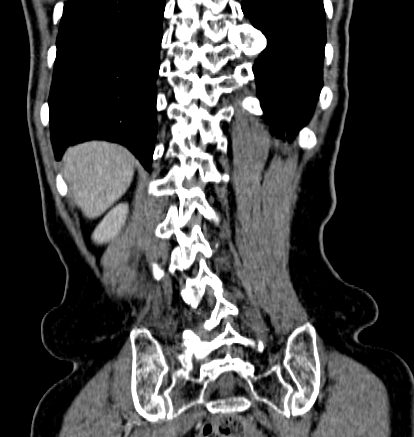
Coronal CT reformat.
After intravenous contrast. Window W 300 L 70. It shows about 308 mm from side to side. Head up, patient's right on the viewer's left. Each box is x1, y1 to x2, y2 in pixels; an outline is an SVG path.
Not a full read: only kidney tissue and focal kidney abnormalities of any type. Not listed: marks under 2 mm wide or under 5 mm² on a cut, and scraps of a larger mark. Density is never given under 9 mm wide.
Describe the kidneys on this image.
Right kidney tissue: outline M124 202H127L129 204L125 225L122 227L118 233V235L110 242H105L103 244H96L91 238L94 231V228L101 221L102 218L109 210H111L117 204H121Z. The left kidney is not seen on this cut.
The right kidney shows no marked abnormality here.